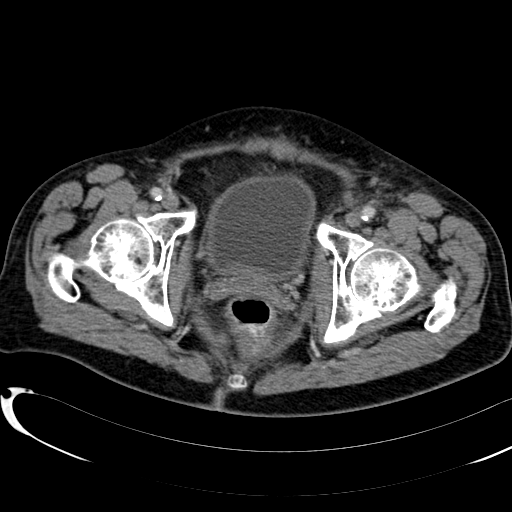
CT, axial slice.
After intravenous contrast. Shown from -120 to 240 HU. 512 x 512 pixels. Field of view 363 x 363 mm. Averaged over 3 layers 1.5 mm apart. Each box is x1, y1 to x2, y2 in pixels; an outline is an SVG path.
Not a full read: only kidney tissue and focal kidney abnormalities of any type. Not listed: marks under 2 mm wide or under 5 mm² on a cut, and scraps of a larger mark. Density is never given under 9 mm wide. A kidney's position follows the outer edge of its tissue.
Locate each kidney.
No kidney is on this slice, which lies roughly 13 cm below the level of the kidneys.
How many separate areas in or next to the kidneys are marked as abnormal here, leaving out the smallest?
None.